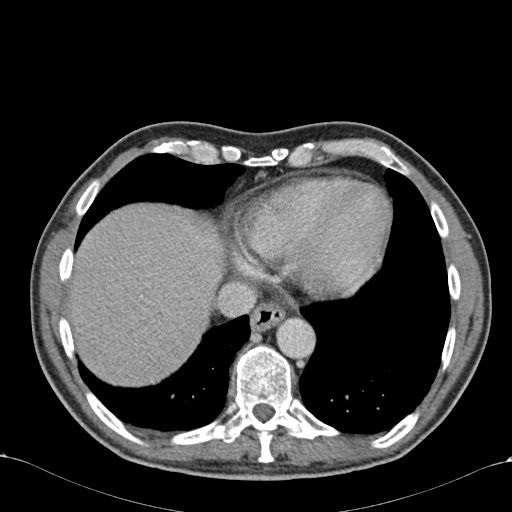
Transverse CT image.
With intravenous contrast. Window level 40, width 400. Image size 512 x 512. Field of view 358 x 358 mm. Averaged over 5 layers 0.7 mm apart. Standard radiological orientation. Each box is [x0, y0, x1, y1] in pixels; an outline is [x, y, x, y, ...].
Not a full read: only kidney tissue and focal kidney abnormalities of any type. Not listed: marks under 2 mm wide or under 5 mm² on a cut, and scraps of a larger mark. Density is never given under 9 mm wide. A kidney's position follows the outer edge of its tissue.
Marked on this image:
No kidney is on this slice, which lies roughly 6 cm above the level of the kidney.